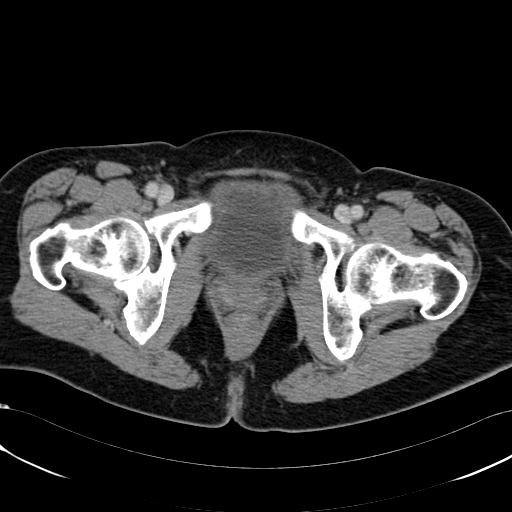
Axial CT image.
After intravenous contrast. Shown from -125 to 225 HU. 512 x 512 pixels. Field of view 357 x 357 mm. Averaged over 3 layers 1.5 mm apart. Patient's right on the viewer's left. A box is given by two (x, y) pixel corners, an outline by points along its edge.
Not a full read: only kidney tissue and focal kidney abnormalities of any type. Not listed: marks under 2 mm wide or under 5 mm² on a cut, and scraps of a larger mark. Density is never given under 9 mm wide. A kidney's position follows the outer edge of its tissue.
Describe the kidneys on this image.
The slice lies below the level of the kidneys, by roughly 15 cm; no kidney tissue is cut.